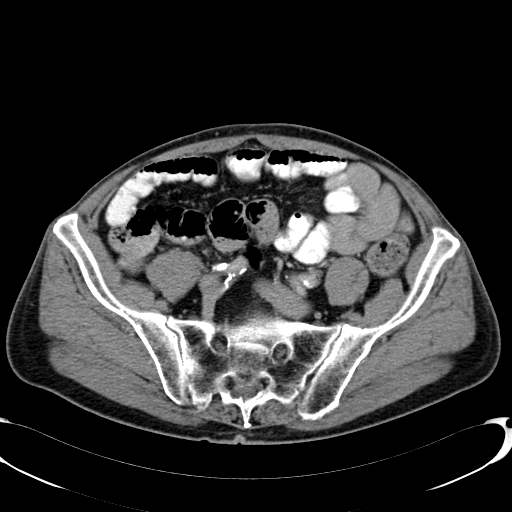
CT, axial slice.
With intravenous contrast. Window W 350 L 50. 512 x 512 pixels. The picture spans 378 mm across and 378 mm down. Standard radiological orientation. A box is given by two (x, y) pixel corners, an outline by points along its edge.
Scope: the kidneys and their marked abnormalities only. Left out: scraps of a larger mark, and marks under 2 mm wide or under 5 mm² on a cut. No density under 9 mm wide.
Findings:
This slice is roughly 5 cm below the level of the kidneys and shows no kidney.